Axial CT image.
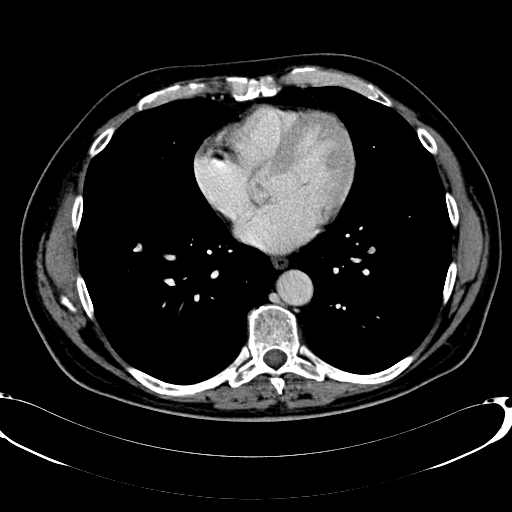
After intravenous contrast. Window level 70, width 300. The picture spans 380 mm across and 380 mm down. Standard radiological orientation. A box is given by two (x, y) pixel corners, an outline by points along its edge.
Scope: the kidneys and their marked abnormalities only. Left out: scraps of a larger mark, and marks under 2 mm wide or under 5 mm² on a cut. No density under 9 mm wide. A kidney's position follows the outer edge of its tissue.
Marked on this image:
No kidney is on this slice, which lies about 7 cm above the level of the kidneys.